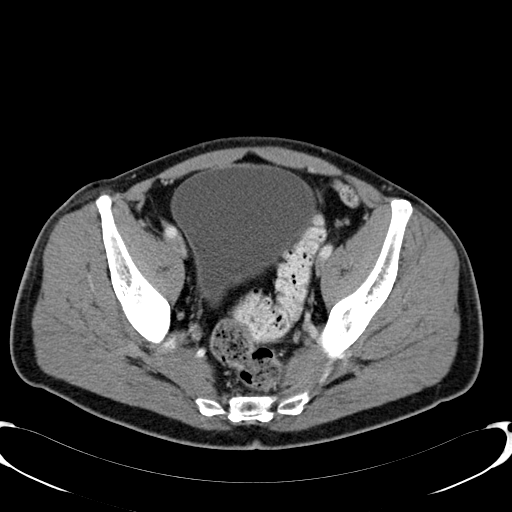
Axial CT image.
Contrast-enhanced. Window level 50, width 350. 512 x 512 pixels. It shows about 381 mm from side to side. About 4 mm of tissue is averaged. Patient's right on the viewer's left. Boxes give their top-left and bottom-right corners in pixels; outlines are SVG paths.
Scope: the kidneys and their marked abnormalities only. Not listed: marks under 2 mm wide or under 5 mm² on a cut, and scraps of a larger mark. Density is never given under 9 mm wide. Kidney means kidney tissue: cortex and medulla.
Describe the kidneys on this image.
This slice is roughly 15 cm below the level of the kidneys and shows no kidney.